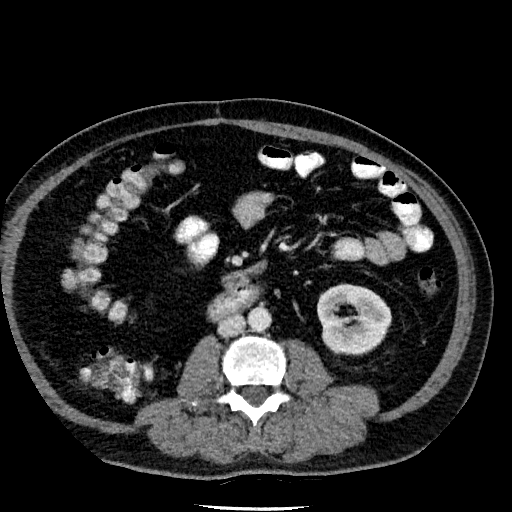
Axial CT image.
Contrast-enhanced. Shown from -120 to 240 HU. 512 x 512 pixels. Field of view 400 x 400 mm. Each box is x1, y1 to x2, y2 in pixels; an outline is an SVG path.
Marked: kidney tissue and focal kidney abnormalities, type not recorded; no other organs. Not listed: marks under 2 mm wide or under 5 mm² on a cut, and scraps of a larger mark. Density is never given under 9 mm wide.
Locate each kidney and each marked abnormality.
The right renal fossa holds no kidney. Left kidney x1=316 y1=282 x2=393 y2=355; the slice crosses its lower pole.
No focal abnormality is marked in the left kidney on this image.